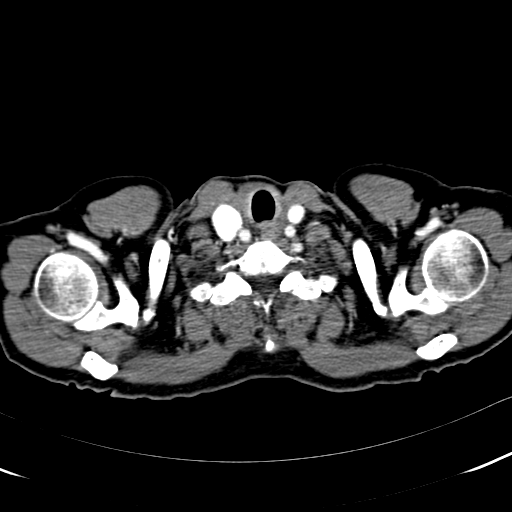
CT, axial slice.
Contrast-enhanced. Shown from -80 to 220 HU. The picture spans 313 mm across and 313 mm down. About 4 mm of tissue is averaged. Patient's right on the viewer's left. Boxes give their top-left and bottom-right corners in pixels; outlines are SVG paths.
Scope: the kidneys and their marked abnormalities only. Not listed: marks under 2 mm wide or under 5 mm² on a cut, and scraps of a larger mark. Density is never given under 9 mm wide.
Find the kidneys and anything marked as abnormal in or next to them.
No kidney is on this slice, which lies roughly 24 cm above the level of the kidneys.